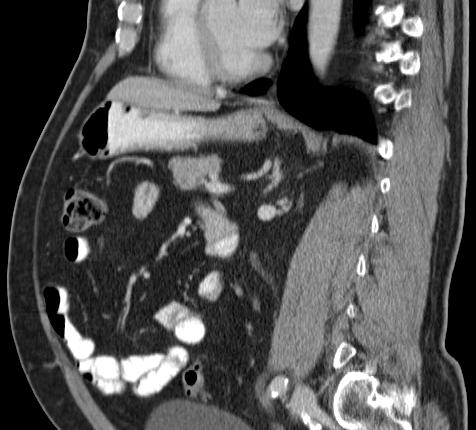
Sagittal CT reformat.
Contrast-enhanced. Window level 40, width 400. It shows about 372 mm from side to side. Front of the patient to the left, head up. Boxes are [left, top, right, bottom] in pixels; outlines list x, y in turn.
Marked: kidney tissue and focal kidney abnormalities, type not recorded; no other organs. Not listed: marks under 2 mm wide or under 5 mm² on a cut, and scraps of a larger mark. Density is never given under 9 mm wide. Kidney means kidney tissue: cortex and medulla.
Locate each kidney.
On the left, this cut meets only the abnormality; it joins the kidney tissue on other slices.
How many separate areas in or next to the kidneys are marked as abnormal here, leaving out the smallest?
One.
- Abnormality of the left kidney, at [331, 182, 345, 197]; seen only at its margin on this cut.